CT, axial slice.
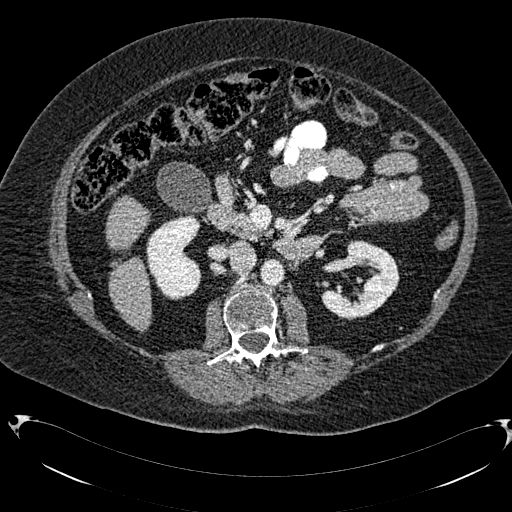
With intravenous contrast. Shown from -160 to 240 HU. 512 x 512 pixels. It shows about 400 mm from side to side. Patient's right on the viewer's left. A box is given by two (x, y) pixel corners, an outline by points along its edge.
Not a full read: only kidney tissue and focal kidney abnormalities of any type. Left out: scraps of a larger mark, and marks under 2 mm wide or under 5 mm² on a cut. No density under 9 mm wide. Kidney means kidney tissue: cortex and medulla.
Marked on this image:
The right renal parenchyma is at (146, 215)-(202, 300). Left kidney tissue: (321, 240)-(401, 321), cut through its mid portion.
No lesion is recorded in either kidney on this cut.